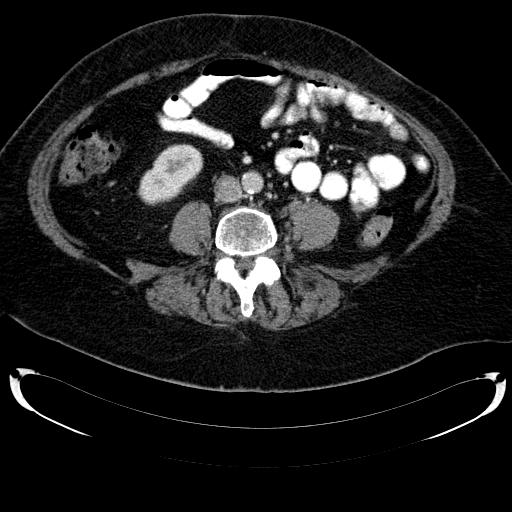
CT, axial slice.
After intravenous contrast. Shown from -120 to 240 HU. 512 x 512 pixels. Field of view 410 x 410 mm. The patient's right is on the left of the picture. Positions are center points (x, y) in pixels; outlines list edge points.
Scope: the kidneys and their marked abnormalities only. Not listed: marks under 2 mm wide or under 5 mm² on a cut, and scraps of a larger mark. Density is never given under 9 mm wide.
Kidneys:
Right kidney tissue: outline (177, 146) (190, 146) (200, 154) (202, 164) (200, 171) (197, 172) (170, 198) (160, 202) (151, 202) (145, 199) (142, 196) (141, 192) (141, 180) (153, 169) (153, 163) (160, 155) (163, 154) (170, 147). The left kidney is not seen on this cut.
No focal abnormality is marked in the right kidney on this image.